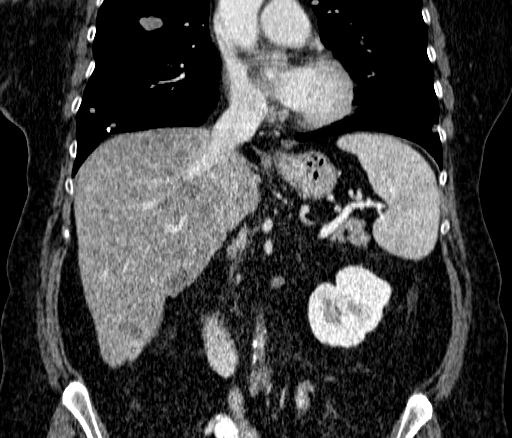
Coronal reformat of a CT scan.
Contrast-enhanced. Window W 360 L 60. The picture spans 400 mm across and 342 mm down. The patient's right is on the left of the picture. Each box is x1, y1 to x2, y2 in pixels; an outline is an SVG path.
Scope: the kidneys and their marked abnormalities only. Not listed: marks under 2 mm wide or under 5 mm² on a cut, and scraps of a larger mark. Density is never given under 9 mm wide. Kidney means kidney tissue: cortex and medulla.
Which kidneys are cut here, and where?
The right kidney is not seen on this cut. The left renal parenchyma is at x1=306 y1=265 x2=393 y2=350.
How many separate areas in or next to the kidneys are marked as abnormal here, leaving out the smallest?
None.
The left kidney shows no marked focal lesion here.